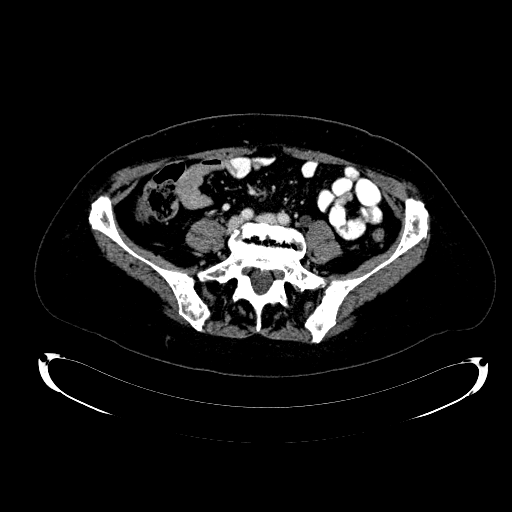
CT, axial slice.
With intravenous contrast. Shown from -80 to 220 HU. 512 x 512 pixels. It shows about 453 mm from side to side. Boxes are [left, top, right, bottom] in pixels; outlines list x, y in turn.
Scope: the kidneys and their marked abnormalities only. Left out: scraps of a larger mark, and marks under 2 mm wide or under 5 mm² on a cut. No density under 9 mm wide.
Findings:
This slice is roughly 3 cm below the level of the kidneys and shows no kidney.